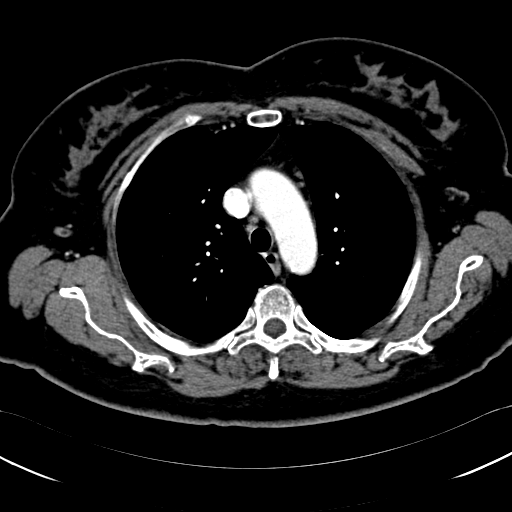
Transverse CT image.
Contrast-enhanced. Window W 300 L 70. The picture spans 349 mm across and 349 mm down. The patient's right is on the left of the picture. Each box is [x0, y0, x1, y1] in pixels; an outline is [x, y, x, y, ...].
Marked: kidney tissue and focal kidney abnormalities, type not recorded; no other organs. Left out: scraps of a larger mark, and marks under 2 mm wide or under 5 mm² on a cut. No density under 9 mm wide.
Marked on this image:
No kidney is on this slice, which lies about 15 cm above the level of the kidneys.